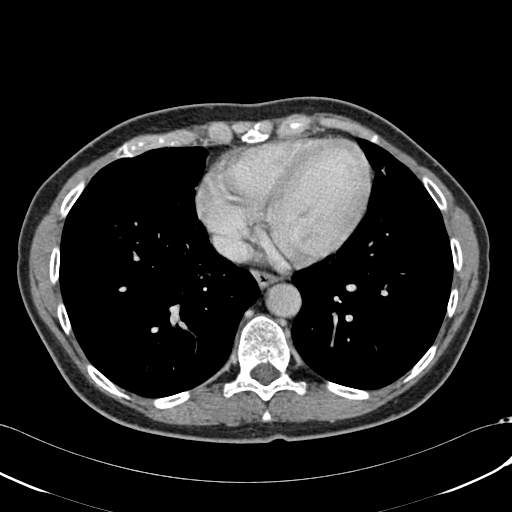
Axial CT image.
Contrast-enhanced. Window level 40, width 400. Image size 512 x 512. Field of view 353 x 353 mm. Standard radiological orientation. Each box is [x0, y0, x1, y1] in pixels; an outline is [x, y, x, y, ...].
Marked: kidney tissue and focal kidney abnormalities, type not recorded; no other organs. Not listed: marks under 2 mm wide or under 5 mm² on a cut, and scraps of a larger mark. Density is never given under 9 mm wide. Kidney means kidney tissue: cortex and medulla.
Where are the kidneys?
The slice lies above the level of the kidneys, by about 7 cm; no kidney tissue is cut.
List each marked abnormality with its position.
None.